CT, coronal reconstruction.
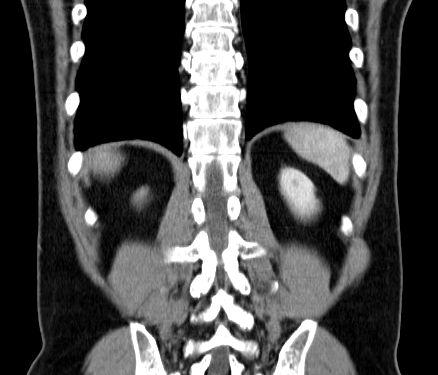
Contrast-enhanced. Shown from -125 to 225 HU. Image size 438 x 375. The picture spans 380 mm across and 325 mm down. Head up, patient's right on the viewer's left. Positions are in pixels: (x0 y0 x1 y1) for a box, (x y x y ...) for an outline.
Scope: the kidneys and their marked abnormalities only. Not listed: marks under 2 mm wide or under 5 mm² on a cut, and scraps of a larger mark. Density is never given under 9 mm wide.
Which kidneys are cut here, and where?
The right renal parenchyma is at (132 187 150 203). Left kidney tissue: outline (284 168 296 168 307 175 312 182 315 187 317 196 318 211 316 213 311 213 310 216 298 216 298 214 294 212 293 206 288 203 279 185 280 172).
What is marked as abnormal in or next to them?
No focal abnormality is marked in either kidney on this image.